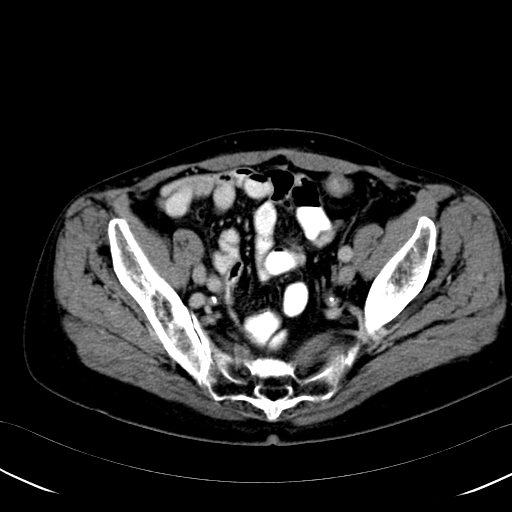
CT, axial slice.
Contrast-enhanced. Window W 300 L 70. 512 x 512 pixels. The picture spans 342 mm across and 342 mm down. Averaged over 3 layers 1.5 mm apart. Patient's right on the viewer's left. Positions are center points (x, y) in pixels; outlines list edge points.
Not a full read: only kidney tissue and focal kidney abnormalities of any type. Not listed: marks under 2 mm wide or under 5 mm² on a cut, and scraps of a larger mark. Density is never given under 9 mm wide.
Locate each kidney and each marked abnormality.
This slice is roughly 9 cm below the level of the kidneys and shows no kidney.